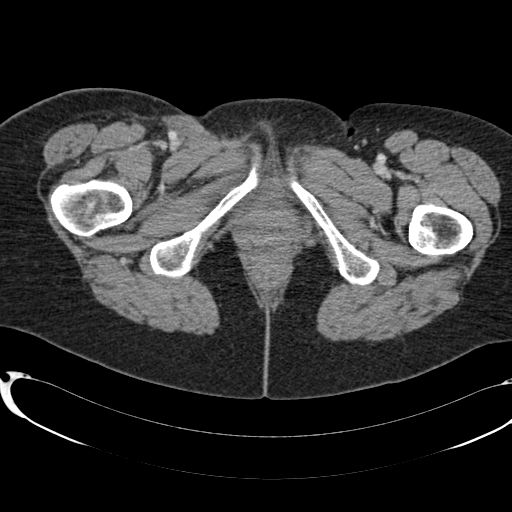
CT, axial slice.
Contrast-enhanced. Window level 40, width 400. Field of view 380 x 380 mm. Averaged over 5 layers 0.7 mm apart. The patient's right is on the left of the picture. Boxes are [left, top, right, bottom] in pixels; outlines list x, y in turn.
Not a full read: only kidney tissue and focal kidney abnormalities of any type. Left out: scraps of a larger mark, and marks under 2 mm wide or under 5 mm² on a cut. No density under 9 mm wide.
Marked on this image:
The slice lies below the level of the kidneys, by roughly 18 cm; no kidney tissue is cut.